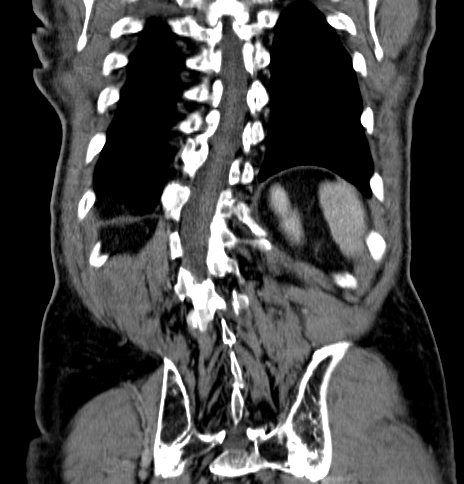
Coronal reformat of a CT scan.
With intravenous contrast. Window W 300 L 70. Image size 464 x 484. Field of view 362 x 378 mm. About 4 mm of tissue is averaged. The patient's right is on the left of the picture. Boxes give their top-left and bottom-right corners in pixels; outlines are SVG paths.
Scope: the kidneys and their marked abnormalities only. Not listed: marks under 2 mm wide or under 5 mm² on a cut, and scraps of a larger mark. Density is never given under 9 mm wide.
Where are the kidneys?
No right kidney on this image. Left kidney tissue: x1=268 y1=183 x2=305 y2=246.
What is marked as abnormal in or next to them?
No focal abnormality is marked in the left kidney on this image.